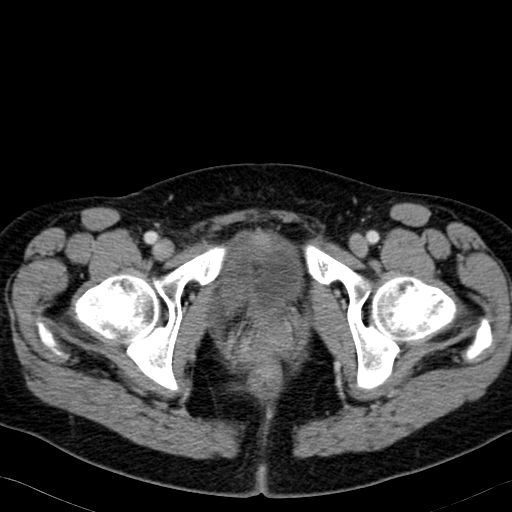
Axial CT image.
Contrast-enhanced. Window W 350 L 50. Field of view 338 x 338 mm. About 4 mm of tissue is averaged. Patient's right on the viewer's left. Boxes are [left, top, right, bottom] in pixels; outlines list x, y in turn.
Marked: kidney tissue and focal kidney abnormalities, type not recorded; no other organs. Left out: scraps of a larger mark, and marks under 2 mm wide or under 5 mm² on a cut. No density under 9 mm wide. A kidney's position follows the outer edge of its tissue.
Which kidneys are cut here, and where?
No kidney is on this slice, which lies about 17 cm below the level of the kidneys.
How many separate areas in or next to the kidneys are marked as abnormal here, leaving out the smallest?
None.